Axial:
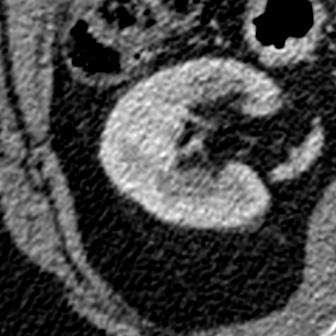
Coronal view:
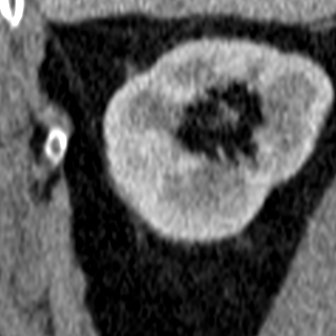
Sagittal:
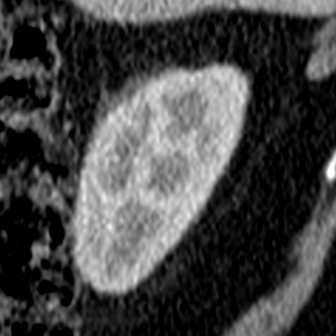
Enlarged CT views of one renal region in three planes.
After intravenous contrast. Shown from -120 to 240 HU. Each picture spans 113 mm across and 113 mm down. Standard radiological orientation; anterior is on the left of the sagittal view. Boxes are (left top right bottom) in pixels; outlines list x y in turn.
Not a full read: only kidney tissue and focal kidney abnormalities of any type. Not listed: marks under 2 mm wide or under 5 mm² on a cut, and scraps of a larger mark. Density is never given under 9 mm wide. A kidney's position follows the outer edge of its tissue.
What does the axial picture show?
Right kidney (98 57 276 233); the slice crosses its middle third.
The right kidney shows no marked focal abnormality here.
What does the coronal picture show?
The right renal parenchyma is at (102 33 334 245).
No focal abnormality is recorded in the right kidney on this cut.
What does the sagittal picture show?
Right kidney tissue: (68 61 250 299).
The right kidney shows no marked focal abnormality here.